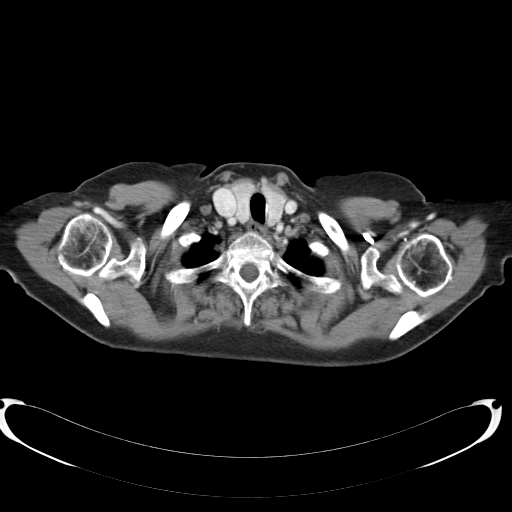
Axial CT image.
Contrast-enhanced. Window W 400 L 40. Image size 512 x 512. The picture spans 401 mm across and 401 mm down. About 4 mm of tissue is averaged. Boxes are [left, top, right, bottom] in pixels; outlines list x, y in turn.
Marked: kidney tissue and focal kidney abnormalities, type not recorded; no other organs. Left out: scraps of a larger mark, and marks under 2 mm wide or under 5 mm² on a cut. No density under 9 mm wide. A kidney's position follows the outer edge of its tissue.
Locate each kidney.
The slice lies above the level of the kidneys, by about 23 cm; no kidney tissue is cut.
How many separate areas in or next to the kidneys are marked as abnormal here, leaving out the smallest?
None.